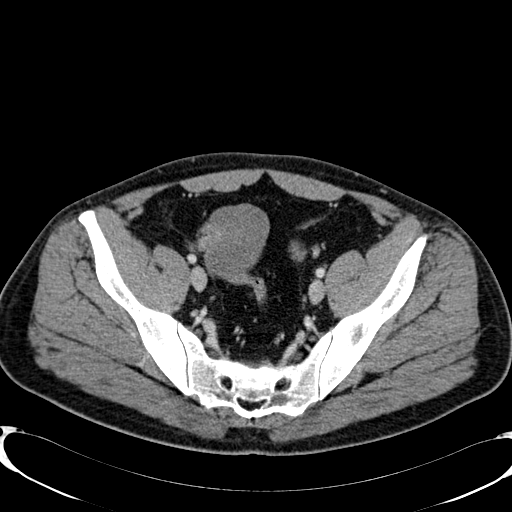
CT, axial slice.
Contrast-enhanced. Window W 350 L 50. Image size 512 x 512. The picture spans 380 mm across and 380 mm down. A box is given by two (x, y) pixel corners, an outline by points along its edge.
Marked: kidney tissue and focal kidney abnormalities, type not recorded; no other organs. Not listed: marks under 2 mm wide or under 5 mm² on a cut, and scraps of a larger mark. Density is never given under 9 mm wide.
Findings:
This slice is roughly 15 cm below the level of the kidneys and shows no kidney.